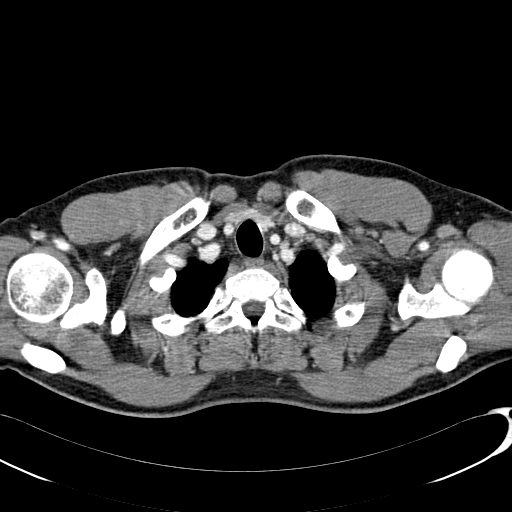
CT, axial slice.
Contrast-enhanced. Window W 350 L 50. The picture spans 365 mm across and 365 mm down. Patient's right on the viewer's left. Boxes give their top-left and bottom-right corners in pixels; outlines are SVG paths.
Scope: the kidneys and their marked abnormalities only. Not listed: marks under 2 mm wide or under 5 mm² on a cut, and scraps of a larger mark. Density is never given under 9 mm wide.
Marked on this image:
This slice is about 27 cm above the level of the kidneys and shows no kidney.